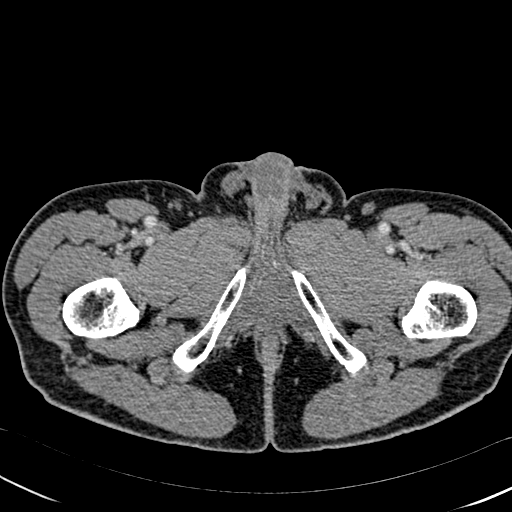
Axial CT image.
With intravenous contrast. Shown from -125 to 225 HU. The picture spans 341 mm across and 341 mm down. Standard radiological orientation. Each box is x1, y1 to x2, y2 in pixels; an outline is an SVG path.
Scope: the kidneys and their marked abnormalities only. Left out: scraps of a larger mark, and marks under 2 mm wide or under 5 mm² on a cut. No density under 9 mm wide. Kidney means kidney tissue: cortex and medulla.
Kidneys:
The slice lies below the level of the kidneys, by about 24 cm; no kidney tissue is cut.